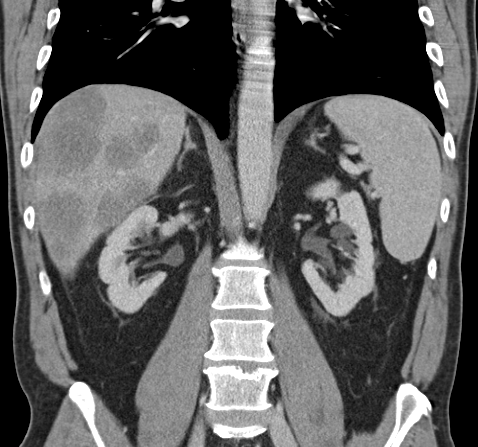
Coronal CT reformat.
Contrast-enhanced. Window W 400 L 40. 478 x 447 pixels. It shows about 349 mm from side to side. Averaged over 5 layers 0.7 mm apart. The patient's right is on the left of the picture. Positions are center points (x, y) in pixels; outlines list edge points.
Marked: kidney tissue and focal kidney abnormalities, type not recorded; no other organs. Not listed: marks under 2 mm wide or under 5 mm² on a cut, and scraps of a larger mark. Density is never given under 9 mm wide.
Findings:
Right kidney tissue: outline (145, 205) (152, 206) (156, 209) (156, 225) (152, 229) (146, 231) (136, 238) (132, 242) (130, 249) (126, 253) (126, 262) (131, 268) (130, 281) (134, 286) (135, 286) (158, 272) (165, 272) (166, 278) (139, 311) (134, 313) (125, 313) (119, 311) (111, 303) (108, 295) (108, 285) (102, 280) (100, 276) (99, 260) (107, 244) (108, 237) (111, 233) (134, 210). Left kidney tissue: outline (331, 179) (338, 183) (339, 188) (343, 193) (354, 191) (360, 195) (365, 210) (367, 212) (368, 220) (370, 222) (372, 232) (372, 245) (375, 253) (374, 284) (368, 295) (361, 299) (353, 310) (344, 317) (334, 317) (326, 311) (322, 303) (319, 301) (319, 299) (312, 291) (302, 272) (303, 264) (307, 260) (312, 260) (319, 265) (320, 275) (335, 292) (336, 292) (339, 289) (344, 283) (346, 277) (352, 272) (355, 257) (354, 251) (356, 249) (356, 246) (354, 243) (356, 237) (347, 226) (341, 223) (338, 209) (338, 201) (335, 198) (324, 200) (313, 199) (309, 195) (310, 190) (313, 187).
| Finding | Site and notes | Size | Density | Location |
|---|---|---|---|---|
| area marked in the renal sinus, left kidney | as with every area marked in the sinus, lesion and collecting system are not told apart | - | - | center (340, 230) |
| area marked in the renal sinus, left kidney | - | - | - | center (346, 245) |
No abnormality is recorded in the right kidney on this cut.